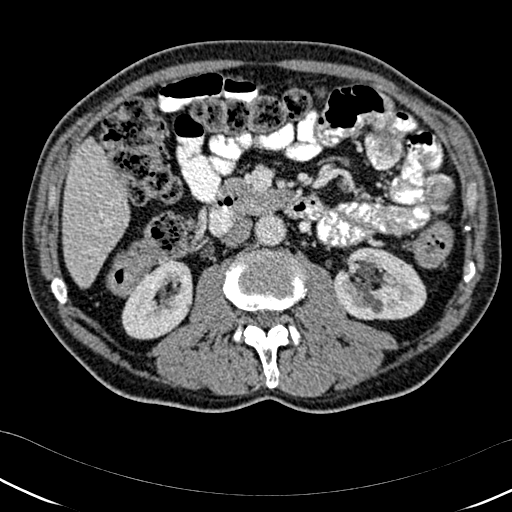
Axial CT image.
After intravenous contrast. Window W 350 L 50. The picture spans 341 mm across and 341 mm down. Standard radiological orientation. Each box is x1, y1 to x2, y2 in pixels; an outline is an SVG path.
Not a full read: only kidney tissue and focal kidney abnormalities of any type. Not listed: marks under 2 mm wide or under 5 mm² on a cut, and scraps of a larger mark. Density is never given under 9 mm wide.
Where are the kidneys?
Right kidney tissue: outline M167 261H176L177 263H182L184 266L188 267L189 271L191 272L193 290L191 294V305L189 306L188 312L186 313L183 320L177 326H175L170 332L163 333L158 338H134L126 332L125 327L123 326V311L125 310L126 303L128 302L129 297L134 293L135 287L138 284H140L150 273L154 272Z. Left kidney tissue: outline M362 248H377L381 251L389 252L390 254L395 255L396 257L413 267L422 281L423 285L426 287L425 303L417 312L409 317L402 319H359L348 313L339 298L337 290L334 287V282L336 276L346 269V262L350 256L358 249Z.
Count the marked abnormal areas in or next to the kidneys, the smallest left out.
None to list on this cut.
The right kidney shows no marked focal lesion here.